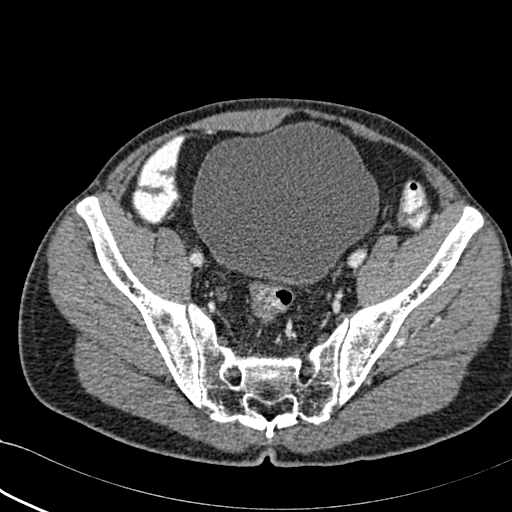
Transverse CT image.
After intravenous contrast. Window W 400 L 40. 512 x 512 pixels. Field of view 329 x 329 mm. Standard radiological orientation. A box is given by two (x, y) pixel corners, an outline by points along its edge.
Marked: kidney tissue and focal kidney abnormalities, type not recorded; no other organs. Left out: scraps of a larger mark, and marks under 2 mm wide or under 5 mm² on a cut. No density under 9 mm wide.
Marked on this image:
The slice lies below the level of the kidney, by roughly 11 cm; no kidney tissue is cut.